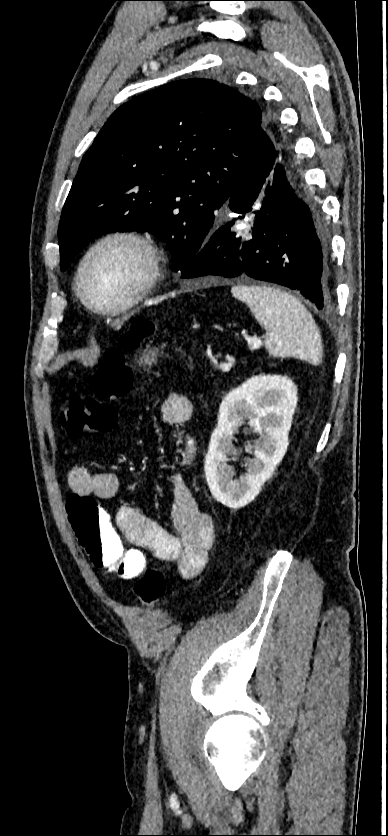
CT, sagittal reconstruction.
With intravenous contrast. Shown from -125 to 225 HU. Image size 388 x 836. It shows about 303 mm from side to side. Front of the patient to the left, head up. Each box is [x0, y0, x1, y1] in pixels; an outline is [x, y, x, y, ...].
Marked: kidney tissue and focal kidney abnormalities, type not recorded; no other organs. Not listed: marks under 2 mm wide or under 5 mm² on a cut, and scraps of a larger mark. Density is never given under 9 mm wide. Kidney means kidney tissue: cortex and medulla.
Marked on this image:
Left kidney tissue: outline [260, 374, 288, 376, 293, 380, 295, 387, 298, 391, 298, 402, 295, 408, 292, 425, 288, 433, 288, 447, 286, 449, 284, 457, 281, 459, 274, 473, 270, 479, 263, 485, 261, 491, 253, 501, 249, 503, 247, 506, 240, 508, 237, 511, 233, 511, 225, 507, 223, 504, 217, 502, 212, 496, 206, 481, 205, 460, 208, 446, 210, 444, 211, 435, 217, 424, 217, 416, 219, 414, 220, 405, 225, 395, 252, 376].
No focal abnormality is marked in the left kidney on this image.